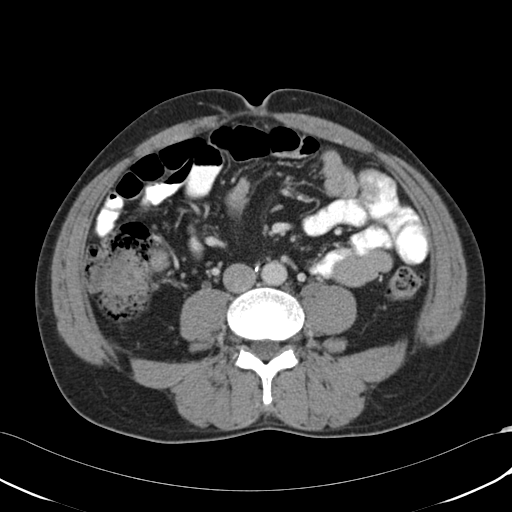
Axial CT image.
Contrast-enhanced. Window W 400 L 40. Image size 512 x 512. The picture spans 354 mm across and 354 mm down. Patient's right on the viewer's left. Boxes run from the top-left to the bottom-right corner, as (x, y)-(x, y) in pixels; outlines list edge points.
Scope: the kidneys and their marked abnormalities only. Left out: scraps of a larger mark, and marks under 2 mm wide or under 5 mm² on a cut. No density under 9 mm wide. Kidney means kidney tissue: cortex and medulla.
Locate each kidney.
The slice lies below the level of the kidneys, by less than 3 cm; no kidney tissue is cut.
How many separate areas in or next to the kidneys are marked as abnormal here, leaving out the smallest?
None.